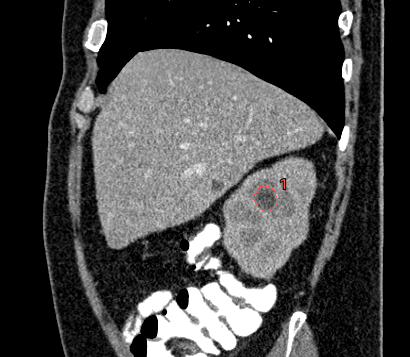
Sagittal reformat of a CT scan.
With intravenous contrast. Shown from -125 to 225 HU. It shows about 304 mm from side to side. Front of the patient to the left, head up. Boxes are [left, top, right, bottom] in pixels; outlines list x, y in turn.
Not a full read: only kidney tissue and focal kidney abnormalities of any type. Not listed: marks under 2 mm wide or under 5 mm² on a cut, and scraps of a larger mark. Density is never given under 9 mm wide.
Right kidney tissue: [221, 156, 318, 279].
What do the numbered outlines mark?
1. Focal abnormality of the right kidney, 1.7 x 1.5 cm, attenuation near -5 HU, darker than the nearby kidney tissue (about 65 HU).